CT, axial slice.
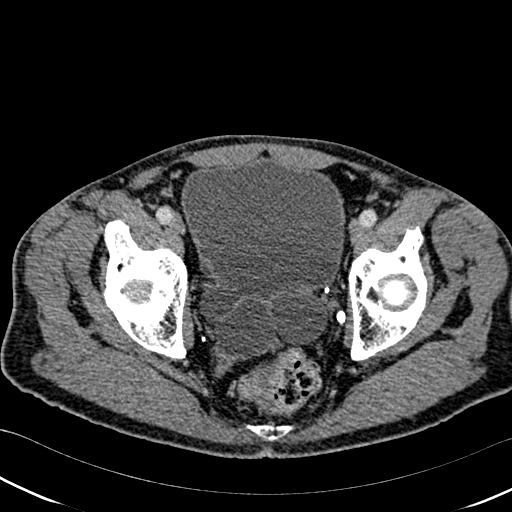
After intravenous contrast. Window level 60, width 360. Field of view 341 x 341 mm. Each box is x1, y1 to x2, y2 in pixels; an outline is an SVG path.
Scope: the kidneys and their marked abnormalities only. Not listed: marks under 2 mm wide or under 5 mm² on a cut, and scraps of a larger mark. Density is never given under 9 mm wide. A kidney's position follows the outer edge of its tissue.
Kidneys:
The slice lies below the level of the kidneys, by roughly 16 cm; no kidney tissue is cut.